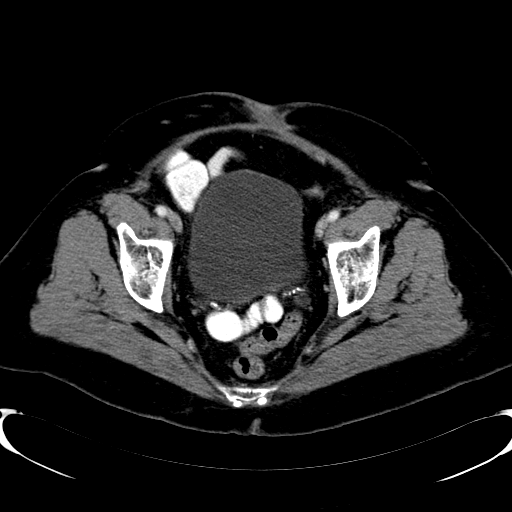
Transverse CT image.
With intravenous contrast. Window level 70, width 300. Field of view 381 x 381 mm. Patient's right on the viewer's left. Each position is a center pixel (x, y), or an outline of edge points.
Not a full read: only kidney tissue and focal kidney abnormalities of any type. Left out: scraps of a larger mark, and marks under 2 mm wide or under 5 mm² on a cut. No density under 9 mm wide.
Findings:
This slice is about 13 cm below the level of the kidneys and shows no kidney.